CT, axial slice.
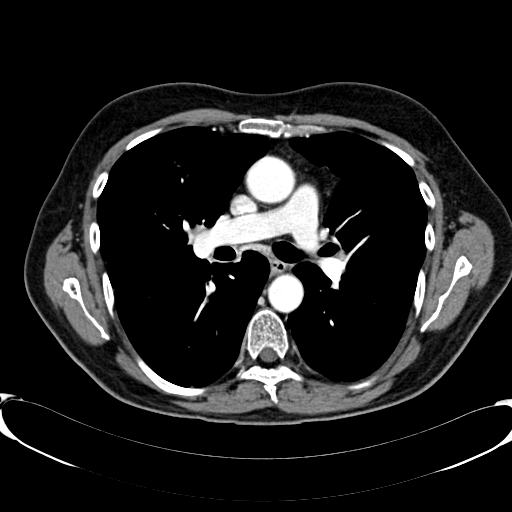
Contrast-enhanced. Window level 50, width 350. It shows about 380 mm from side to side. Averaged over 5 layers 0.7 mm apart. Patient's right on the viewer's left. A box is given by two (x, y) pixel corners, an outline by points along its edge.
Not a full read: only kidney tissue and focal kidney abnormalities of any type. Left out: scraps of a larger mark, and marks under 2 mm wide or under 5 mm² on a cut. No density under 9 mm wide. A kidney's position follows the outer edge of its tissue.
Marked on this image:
This slice is about 19 cm above the level of the kidneys and shows no kidney.